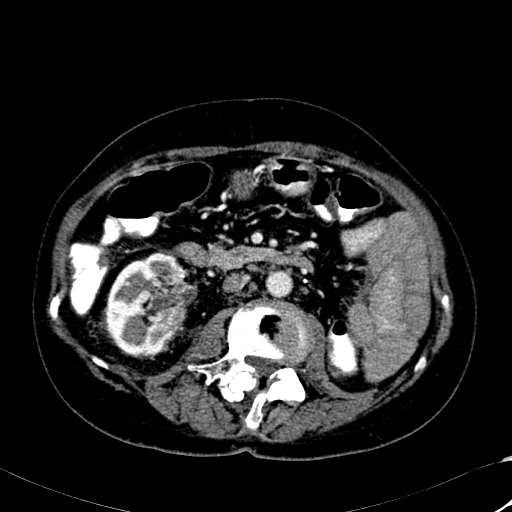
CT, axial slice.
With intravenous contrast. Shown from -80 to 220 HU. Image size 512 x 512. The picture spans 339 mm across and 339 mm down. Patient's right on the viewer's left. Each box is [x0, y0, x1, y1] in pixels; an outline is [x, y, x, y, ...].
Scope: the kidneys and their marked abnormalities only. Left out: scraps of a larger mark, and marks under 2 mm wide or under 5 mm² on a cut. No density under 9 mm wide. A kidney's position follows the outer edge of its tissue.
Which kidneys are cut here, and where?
Right kidney tissue: outline [154, 253, 164, 253, 164, 255, 168, 256, 178, 263, 180, 267, 183, 269, 183, 278, 176, 279, 172, 282, 178, 283, 177, 285, 164, 286, 163, 286, 166, 288, 165, 290, 151, 291, 149, 294, 148, 305, 143, 308, 145, 310, 143, 311, 145, 312, 143, 312, 146, 313, 146, 316, 148, 318, 150, 318, 155, 315, 161, 315, 161, 317, 162, 313, 170, 311, 170, 308, 185, 307, 185, 319, 183, 311, 182, 320, 176, 331, 170, 336, 168, 344, 162, 351, 155, 356, 150, 357, 144, 355, 131, 355, 122, 351, 115, 340, 111, 329, 109, 328, 109, 295, 115, 282, 122, 272, 129, 266, 144, 261, 151, 254]. The left renal fossa holds no kidney.
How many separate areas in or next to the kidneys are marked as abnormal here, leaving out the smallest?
None.
No lesion is recorded in the right kidney on this cut.